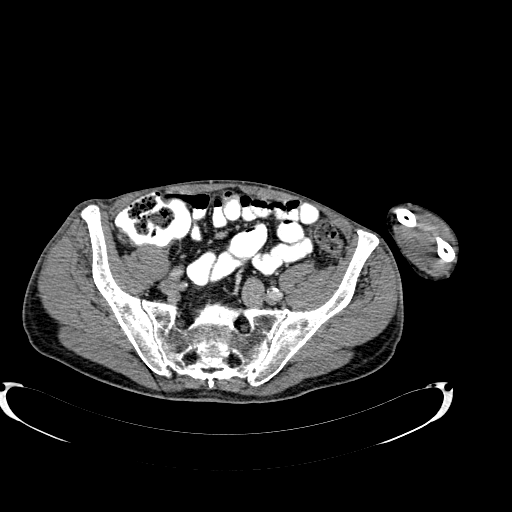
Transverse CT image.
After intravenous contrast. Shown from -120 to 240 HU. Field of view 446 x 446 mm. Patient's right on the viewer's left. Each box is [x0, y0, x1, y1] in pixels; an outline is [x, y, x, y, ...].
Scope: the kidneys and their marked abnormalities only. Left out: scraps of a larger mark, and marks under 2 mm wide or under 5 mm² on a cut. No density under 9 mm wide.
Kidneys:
The slice lies below the level of the kidneys, by about 8 cm; no kidney tissue is cut.